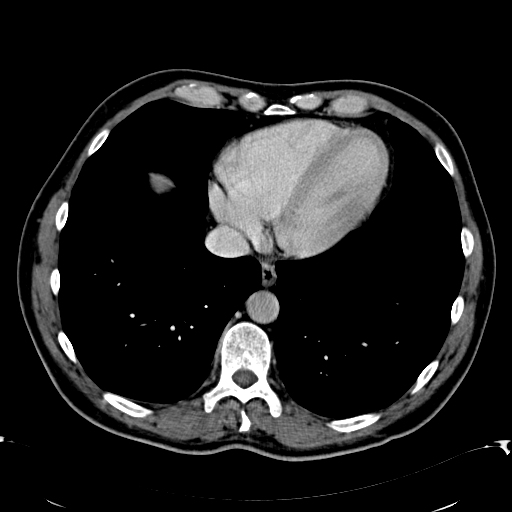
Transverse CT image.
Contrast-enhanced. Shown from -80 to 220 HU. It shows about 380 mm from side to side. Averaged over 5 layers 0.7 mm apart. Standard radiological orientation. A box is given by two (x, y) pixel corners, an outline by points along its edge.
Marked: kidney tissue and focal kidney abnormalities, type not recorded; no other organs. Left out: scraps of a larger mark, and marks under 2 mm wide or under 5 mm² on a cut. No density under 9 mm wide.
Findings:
No kidney is on this slice, which lies roughly 4 cm above the level of the kidneys.